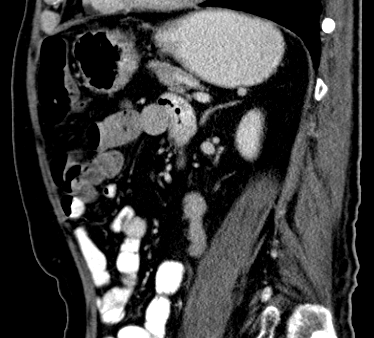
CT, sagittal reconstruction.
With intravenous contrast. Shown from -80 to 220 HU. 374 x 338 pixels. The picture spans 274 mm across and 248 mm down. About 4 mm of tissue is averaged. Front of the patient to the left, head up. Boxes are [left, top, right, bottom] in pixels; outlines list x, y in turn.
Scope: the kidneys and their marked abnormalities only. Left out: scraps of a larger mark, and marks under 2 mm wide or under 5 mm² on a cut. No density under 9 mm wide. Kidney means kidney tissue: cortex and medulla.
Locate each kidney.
Left kidney [233, 107, 265, 162].
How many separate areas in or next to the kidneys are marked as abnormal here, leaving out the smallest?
None.
No lesion is recorded in the left kidney on this cut.